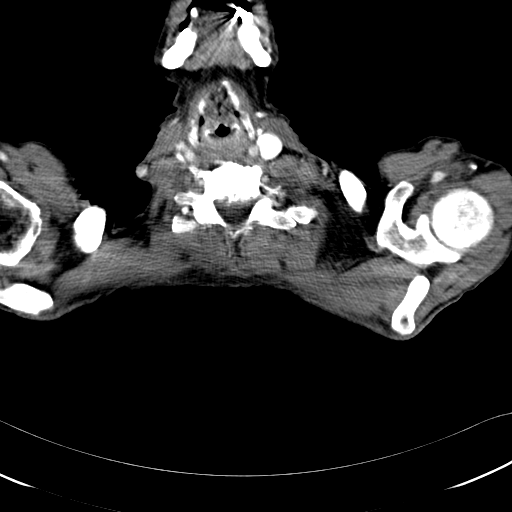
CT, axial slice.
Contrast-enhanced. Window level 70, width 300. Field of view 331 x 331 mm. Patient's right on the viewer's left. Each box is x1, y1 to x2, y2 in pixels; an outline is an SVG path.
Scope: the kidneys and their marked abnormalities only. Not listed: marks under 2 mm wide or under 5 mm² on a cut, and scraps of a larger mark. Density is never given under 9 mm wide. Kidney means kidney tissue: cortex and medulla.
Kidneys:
The slice lies above the level of the kidneys, by about 25 cm; no kidney tissue is cut.